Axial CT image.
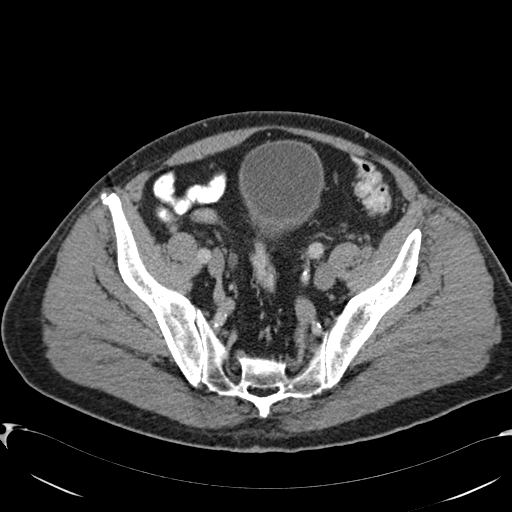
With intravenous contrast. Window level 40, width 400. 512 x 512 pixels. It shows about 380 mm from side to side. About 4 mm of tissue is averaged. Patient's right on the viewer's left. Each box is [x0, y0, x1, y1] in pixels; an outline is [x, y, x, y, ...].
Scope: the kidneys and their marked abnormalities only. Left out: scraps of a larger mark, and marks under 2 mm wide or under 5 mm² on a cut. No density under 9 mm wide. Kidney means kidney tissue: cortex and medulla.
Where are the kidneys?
The slice lies below the level of the kidney, by about 12 cm; no kidney tissue is cut.
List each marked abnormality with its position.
None.